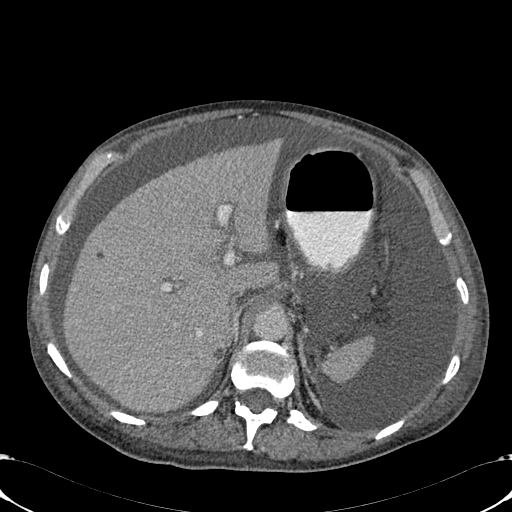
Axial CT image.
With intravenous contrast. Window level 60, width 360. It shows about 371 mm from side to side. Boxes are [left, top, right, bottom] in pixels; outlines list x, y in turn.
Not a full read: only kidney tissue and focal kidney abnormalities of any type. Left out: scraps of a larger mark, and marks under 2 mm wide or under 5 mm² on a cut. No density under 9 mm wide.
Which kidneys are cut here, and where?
The slice lies above the level of the kidneys, by less than 3 cm; no kidney tissue is cut.
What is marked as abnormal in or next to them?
None.